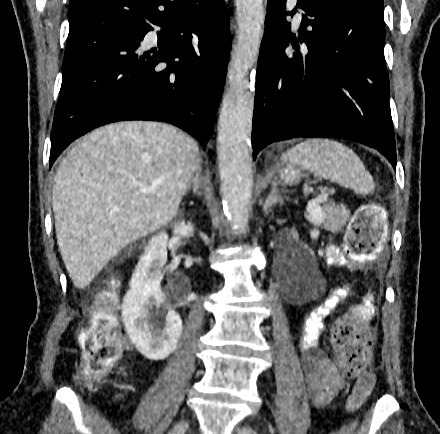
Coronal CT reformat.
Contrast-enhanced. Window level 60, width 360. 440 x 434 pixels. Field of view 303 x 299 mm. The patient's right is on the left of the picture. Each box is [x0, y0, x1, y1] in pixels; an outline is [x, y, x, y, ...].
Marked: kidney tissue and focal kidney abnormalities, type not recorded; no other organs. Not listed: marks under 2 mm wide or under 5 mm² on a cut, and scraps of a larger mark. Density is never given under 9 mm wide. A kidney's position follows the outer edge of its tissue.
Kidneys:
Right kidney tissue: in two parts, outline [160, 233, 168, 238, 166, 248, 166, 259, 163, 269, 160, 272, 160, 290, 163, 294, 163, 298, 153, 304, 150, 311, 150, 321, 152, 323, 163, 324, 165, 322, 168, 311, 173, 310, 180, 318, 182, 326, 174, 351, 167, 358, 164, 358, 161, 361, 153, 361, 149, 359, 133, 344, 126, 332, 122, 310, 125, 303, 126, 294, 132, 289, 132, 282, 134, 279, 135, 271, 140, 260, 143, 254, 152, 244, 153, 239] and [174, 221, 194, 237]. No left kidney on this image.
No focal abnormality is marked in the right kidney on this image.